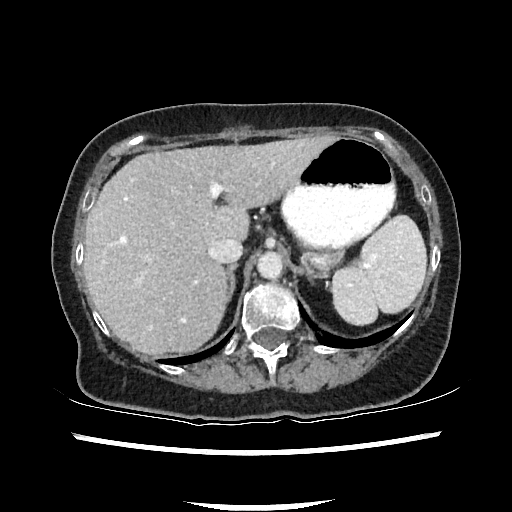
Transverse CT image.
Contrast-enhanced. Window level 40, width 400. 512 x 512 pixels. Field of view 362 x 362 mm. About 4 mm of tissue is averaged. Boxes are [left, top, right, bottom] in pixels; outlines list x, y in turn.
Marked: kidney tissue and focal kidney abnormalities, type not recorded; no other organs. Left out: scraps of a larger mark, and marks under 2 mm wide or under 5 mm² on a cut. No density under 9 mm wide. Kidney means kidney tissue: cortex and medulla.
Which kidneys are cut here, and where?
No kidney is on this slice, which lies less than 3 cm above the level of the kidneys.
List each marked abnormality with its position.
None.